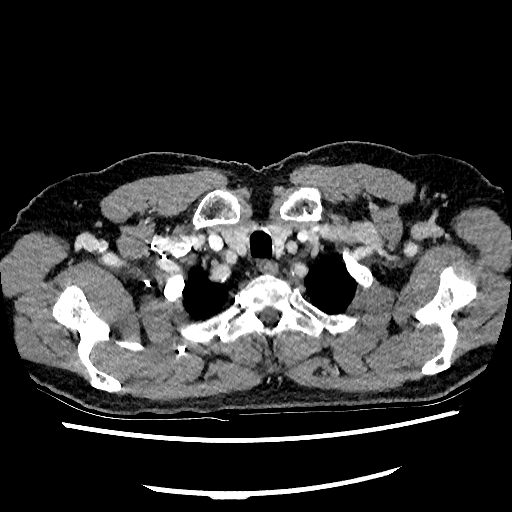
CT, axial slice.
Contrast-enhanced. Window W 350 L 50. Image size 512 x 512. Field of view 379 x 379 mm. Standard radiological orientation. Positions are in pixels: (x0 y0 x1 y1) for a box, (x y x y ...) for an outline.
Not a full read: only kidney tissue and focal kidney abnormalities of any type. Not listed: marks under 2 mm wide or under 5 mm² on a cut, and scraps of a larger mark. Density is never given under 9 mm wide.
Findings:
The slice lies above the level of the kidneys, by about 27 cm; no kidney tissue is cut.